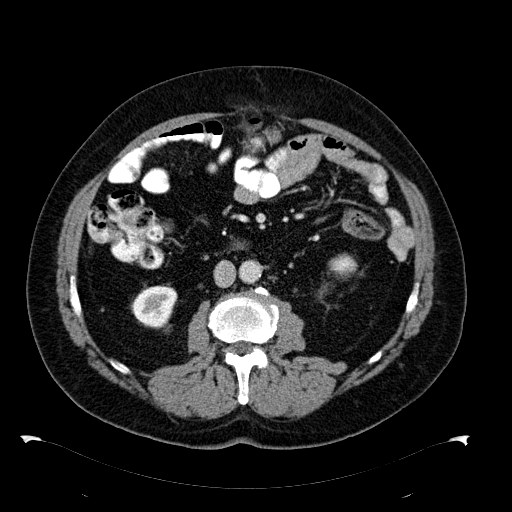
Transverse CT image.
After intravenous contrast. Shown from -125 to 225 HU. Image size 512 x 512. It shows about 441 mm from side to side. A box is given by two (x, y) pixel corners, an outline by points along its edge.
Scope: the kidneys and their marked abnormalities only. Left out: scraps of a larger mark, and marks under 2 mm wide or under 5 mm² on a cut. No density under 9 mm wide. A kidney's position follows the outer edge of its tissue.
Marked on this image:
Right kidney tissue: outline (152, 287) (170, 287) (176, 293) (176, 301) (173, 306) (171, 316) (168, 319) (167, 323) (161, 327) (153, 327) (139, 322) (134, 313) (134, 310) (132, 309) (132, 304) (134, 303) (138, 295) (141, 294) (144, 290), at the level of its lower pole. Left kidney tissue: outline (342, 255) (346, 255) (347, 257) (351, 258) (355, 262) (356, 265) (355, 271) (343, 275) (333, 271) (331, 268) (331, 261) (333, 259) (341, 257), at the level of its lower pole.
No lesion is recorded in either kidney on this cut.